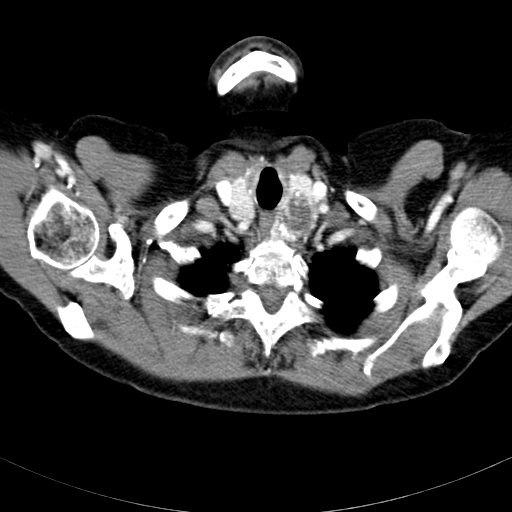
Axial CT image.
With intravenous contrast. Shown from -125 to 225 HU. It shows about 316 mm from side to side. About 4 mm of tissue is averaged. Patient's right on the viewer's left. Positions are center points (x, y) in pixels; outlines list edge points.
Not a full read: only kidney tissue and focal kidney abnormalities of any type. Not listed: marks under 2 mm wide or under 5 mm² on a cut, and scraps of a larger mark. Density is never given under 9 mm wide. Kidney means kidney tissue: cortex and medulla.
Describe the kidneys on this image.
The slice lies above the level of the kidneys, by about 18 cm; no kidney tissue is cut.